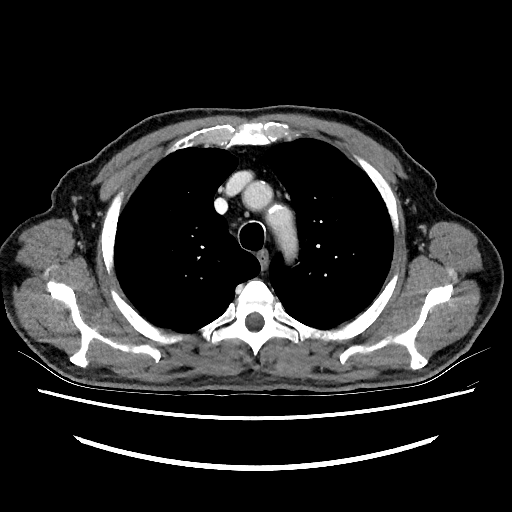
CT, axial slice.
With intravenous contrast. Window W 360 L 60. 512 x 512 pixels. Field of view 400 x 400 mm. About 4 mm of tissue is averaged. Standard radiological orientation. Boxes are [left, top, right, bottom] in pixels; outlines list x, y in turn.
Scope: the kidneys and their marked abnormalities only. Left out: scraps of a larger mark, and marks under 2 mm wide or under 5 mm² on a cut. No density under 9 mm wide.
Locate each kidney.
No kidney is on this slice, which lies about 18 cm above the level of the kidneys.
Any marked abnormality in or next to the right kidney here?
No.
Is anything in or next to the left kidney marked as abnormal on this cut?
No.